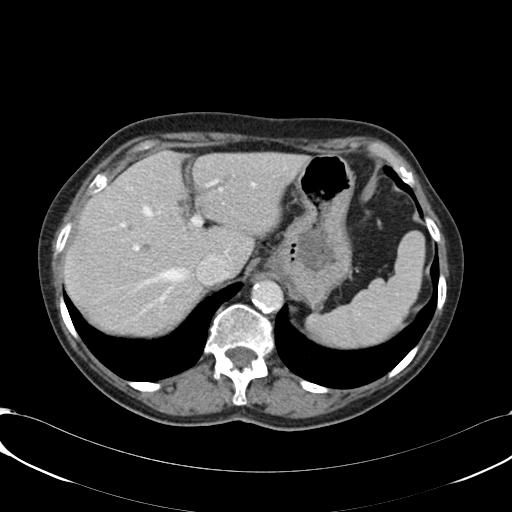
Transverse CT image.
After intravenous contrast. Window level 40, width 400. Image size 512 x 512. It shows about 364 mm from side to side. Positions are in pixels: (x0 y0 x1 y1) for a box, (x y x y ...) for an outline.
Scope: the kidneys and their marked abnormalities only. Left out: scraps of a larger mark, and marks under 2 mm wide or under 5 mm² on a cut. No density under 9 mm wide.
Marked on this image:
No kidney is on this slice, which lies roughly 4 cm above the level of the kidneys.